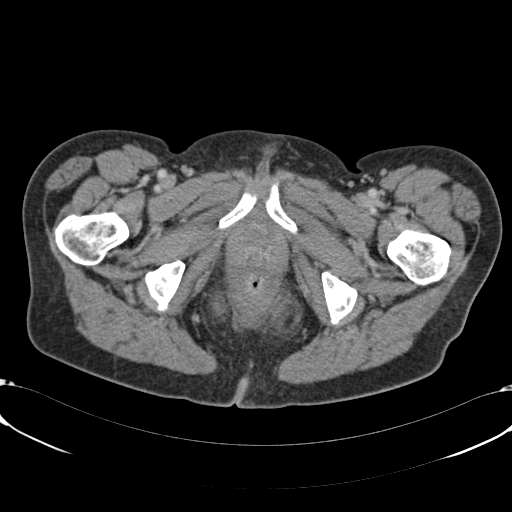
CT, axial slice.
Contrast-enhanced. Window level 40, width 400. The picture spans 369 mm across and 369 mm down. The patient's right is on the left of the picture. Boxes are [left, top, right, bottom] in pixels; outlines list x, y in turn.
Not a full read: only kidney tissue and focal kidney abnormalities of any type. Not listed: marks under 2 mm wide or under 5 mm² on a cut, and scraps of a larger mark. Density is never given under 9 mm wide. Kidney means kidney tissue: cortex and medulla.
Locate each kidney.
No kidney is on this slice, which lies roughly 20 cm below the level of the kidneys.
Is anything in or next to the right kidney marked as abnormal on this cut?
No.
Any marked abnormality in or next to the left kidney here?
No.